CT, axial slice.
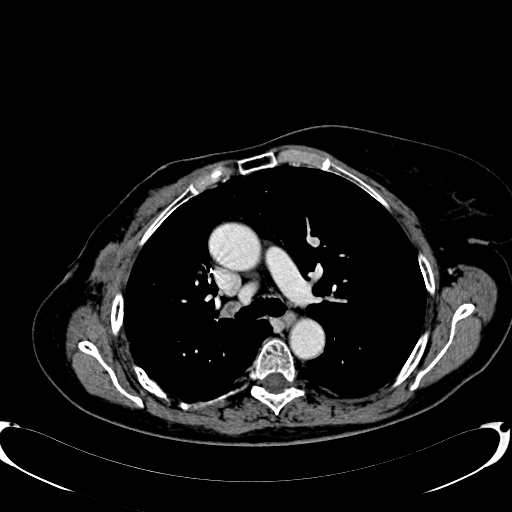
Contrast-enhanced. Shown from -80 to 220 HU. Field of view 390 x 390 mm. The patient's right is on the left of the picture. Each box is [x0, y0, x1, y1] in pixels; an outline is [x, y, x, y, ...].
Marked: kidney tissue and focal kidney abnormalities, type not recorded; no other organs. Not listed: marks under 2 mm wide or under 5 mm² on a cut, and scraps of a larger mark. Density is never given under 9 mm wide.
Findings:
This slice is roughly 18 cm above the level of the kidney and shows no kidney.